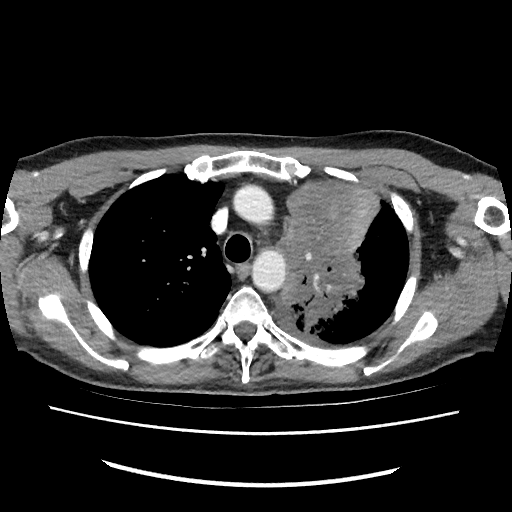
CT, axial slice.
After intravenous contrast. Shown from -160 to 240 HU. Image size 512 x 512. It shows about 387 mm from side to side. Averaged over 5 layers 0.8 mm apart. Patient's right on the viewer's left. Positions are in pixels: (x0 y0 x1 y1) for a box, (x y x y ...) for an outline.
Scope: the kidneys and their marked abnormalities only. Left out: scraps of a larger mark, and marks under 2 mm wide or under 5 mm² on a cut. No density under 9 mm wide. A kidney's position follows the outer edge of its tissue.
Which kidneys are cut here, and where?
This slice is about 21 cm above the level of the kidney and shows no kidney.
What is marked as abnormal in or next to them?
None.